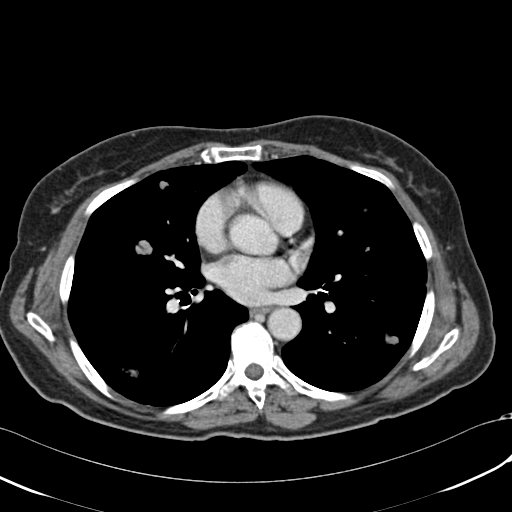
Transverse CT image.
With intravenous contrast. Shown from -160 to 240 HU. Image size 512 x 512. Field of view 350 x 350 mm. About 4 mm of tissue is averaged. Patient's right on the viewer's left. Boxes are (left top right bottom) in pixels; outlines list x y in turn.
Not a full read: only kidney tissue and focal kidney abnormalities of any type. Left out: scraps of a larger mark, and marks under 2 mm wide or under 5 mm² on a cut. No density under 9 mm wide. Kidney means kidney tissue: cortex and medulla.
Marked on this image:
No kidney is on this slice, which lies roughly 13 cm above the level of the kidneys.